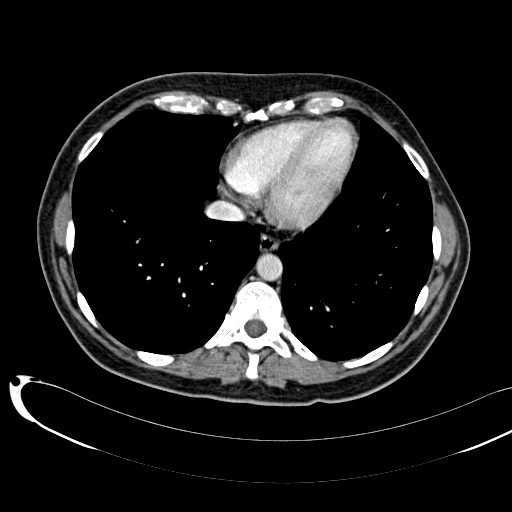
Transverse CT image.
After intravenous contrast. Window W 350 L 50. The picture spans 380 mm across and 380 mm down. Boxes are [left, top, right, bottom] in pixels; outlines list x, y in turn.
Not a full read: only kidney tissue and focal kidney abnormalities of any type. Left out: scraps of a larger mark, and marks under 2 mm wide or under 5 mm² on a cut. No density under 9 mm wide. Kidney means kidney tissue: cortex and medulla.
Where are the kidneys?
The slice lies above the level of the kidneys, by roughly 6 cm; no kidney tissue is cut.
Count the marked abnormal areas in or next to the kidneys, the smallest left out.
None.